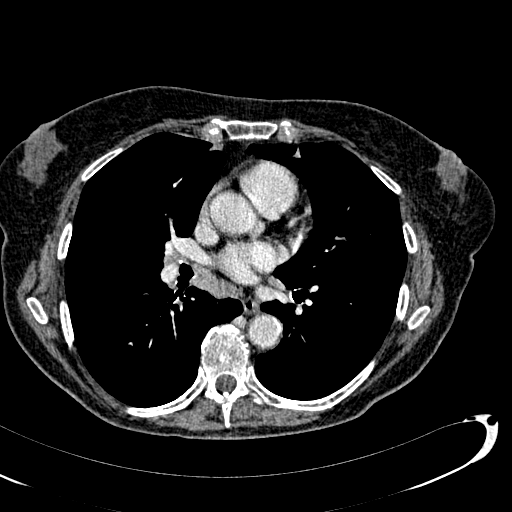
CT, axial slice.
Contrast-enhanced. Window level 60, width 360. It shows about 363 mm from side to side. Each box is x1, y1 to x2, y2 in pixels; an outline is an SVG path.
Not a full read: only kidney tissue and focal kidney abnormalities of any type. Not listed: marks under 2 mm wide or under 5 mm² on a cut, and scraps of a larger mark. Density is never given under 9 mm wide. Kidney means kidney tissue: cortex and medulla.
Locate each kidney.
The slice lies above the level of the kidneys, by about 12 cm; no kidney tissue is cut.
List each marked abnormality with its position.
None.